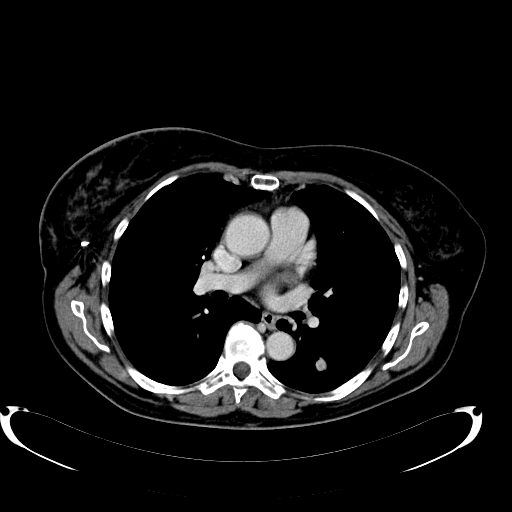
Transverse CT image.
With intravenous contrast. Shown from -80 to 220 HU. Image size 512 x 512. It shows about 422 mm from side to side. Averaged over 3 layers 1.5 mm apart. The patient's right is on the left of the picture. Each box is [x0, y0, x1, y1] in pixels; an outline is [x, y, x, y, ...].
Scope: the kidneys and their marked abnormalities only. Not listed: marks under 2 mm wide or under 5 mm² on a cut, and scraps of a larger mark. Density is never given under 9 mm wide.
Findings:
This slice is roughly 12 cm above the level of the kidneys and shows no kidney.